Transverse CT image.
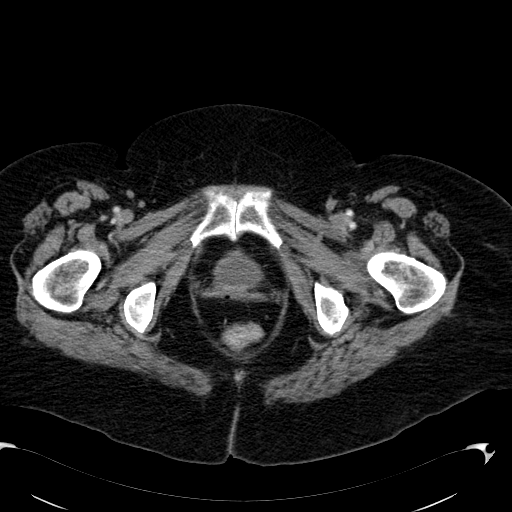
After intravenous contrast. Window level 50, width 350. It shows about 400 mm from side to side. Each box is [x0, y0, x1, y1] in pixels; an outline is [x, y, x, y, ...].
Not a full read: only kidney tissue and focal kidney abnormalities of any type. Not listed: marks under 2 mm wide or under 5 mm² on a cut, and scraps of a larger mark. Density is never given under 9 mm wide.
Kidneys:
This slice is about 21 cm below the level of the kidneys and shows no kidney.